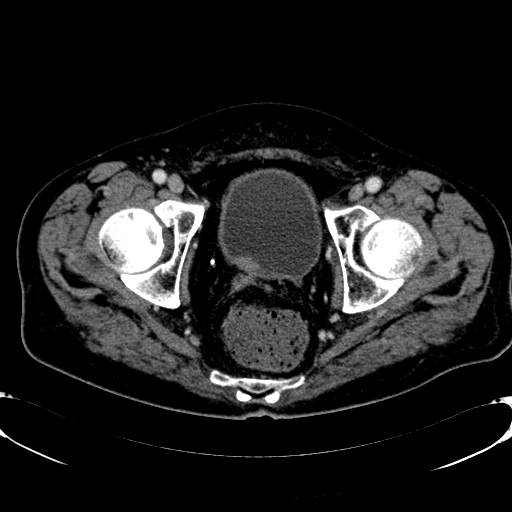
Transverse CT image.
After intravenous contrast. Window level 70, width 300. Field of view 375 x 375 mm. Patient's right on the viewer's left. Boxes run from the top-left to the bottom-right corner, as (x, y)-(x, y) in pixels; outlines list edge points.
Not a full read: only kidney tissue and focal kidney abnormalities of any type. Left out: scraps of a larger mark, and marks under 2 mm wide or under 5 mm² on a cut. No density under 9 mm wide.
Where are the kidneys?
This slice is roughly 16 cm below the level of the kidneys and shows no kidney.
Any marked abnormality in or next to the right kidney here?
No.
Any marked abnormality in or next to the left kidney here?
No.